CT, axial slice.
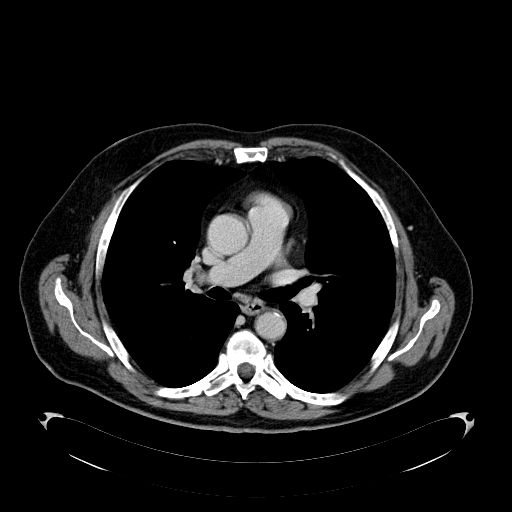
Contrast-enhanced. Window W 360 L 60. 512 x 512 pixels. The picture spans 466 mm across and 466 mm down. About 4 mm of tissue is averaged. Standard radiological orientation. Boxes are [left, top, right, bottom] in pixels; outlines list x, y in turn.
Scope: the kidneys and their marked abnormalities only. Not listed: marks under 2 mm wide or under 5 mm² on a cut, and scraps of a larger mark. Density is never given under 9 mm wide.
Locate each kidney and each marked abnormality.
The slice lies above the level of the kidneys, by about 19 cm; no kidney tissue is cut.